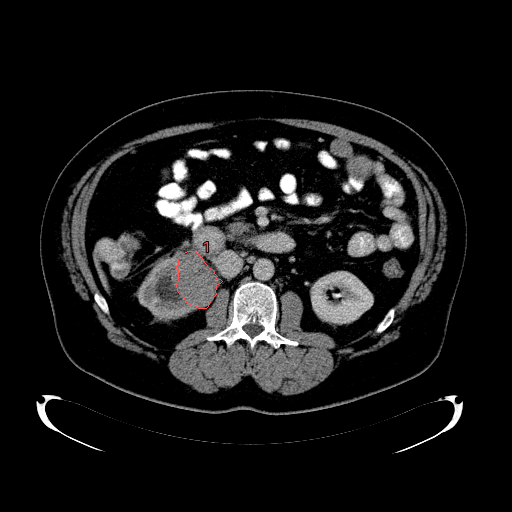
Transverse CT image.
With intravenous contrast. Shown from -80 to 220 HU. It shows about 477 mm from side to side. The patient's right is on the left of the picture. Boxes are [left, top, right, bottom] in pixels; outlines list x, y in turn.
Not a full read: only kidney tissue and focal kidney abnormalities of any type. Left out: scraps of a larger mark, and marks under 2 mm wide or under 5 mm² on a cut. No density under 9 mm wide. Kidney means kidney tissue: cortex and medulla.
Right kidney tissue: outline [176, 253, 179, 253, 178, 255, 182, 257, 180, 260, 180, 266, 178, 267, 178, 268, 180, 269, 180, 282, 178, 284, 179, 291, 174, 289, 166, 280, 161, 282, 158, 285, 157, 290, 160, 294, 171, 298, 175, 297, 178, 294, 178, 292, 181, 292, 185, 294, 188, 302, 195, 304, 198, 308, 186, 316, 168, 319, 159, 318, 142, 305, 139, 300, 139, 291, 152, 270, 162, 261, 172, 257]. Left kidney tissue: outline [342, 271, 351, 273, 350, 274, 353, 276, 357, 276, 354, 278, 359, 280, 373, 294, 374, 302, 373, 305, 359, 318, 346, 324, 336, 324, 328, 322, 317, 316, 313, 309, 311, 301, 311, 290, 314, 284, 321, 278, 328, 276, 332, 273].
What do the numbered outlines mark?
1. 55 by 38 mm lesion of the right kidney, medial part, average density 65 HU, close to the kidney tissue beside it (about 65 HU).